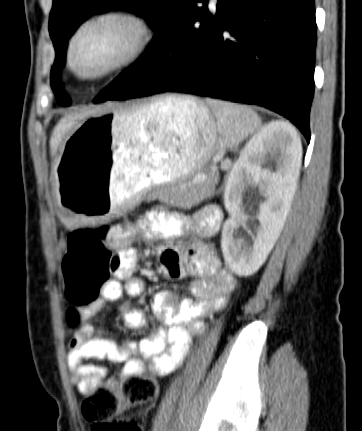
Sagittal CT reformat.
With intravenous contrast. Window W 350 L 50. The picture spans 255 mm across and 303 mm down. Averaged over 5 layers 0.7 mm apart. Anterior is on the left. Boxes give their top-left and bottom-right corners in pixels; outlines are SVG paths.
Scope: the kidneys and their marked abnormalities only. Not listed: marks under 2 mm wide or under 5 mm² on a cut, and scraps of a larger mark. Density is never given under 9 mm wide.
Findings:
Left kidney tissue: x1=219 y1=118 x2=304 y2=279.
The left kidney shows no marked focal abnormality here.